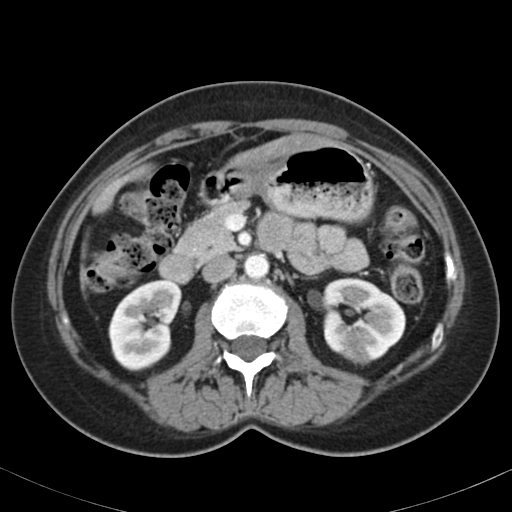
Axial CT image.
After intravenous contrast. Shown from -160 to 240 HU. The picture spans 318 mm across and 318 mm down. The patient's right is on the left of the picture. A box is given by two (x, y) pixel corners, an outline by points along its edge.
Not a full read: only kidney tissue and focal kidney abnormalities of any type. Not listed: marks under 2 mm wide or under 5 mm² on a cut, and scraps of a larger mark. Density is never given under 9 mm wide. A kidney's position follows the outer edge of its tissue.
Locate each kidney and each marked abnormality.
The right renal parenchyma is at (108, 278)-(184, 371). Left kidney tissue: outline (340, 279) (364, 279) (362, 280) (373, 284) (382, 292) (394, 299) (405, 312) (405, 331) (401, 338) (381, 357) (374, 359) (374, 361) (369, 361) (370, 357) (366, 350) (361, 346) (345, 344) (338, 353) (333, 351) (327, 344) (324, 331) (325, 316) (329, 311) (339, 312) (342, 321) (345, 324) (343, 325) (346, 328) (349, 329) (355, 329) (357, 327) (354, 324) (359, 321) (365, 321) (367, 324) (368, 322) (368, 312) (366, 309) (364, 310) (354, 308) (348, 302) (341, 302) (337, 305) (330, 305) (327, 303) (325, 299) (326, 287) (330, 283).
- Focal lesion of the left kidney, posterior part, 20 x 11 mm, at (338, 343)-(371, 365); about 75 HU inside, lower than the kidney tissue beside it (about 115 HU).
The right kidney shows no marked focal lesion here.